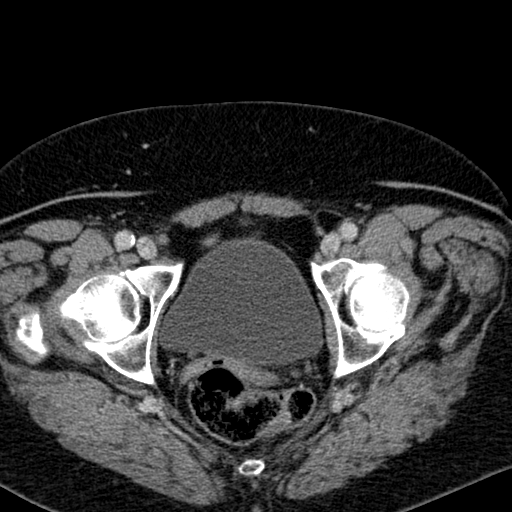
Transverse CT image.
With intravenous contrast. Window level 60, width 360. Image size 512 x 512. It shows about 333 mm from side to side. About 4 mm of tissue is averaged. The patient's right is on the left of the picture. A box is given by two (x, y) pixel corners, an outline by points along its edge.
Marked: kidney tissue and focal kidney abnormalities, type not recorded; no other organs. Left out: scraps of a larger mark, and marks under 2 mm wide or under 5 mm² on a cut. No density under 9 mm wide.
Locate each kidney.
No kidney is on this slice, which lies roughly 15 cm below the level of the kidneys.
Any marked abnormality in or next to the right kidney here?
No.
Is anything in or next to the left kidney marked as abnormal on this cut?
No.